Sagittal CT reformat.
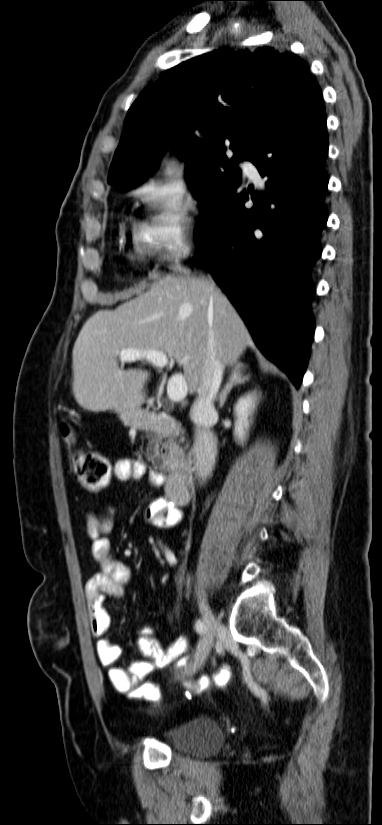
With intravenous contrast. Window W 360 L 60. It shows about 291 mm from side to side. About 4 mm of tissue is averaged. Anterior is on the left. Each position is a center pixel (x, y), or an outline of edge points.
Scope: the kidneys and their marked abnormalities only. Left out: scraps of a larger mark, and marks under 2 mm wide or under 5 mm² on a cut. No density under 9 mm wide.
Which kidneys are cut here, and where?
Right kidney tissue: outline (247, 396) (252, 396) (254, 398) (255, 406) (251, 413) (250, 425) (248, 427) (246, 437) (244, 439) (244, 441) (240, 441) (235, 432) (235, 426) (237, 424) (237, 406) (239, 401) (243, 397).
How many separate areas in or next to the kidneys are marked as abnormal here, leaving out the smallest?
None.
The right kidney shows no marked focal abnormality here.